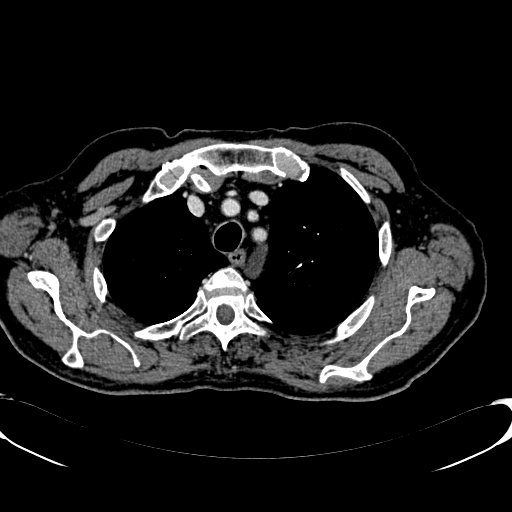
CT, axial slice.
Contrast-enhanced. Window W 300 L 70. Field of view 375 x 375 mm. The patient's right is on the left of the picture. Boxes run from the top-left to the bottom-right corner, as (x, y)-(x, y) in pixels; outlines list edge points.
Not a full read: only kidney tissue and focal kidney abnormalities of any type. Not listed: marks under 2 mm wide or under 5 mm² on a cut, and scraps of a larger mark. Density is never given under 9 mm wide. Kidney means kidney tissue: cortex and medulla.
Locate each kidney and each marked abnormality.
This slice is about 23 cm above the level of the kidneys and shows no kidney.